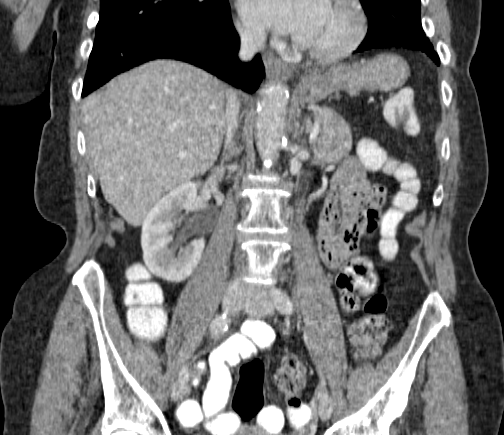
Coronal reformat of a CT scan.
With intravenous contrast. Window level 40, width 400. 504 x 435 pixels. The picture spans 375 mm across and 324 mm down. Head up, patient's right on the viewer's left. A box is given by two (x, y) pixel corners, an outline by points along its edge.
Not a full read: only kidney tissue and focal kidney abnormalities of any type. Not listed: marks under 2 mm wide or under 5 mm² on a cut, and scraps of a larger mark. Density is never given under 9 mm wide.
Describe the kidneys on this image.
Right kidney tissue: (139, 179)-(207, 286). No left kidney on this image.
No focal abnormality is recorded in the right kidney on this cut.